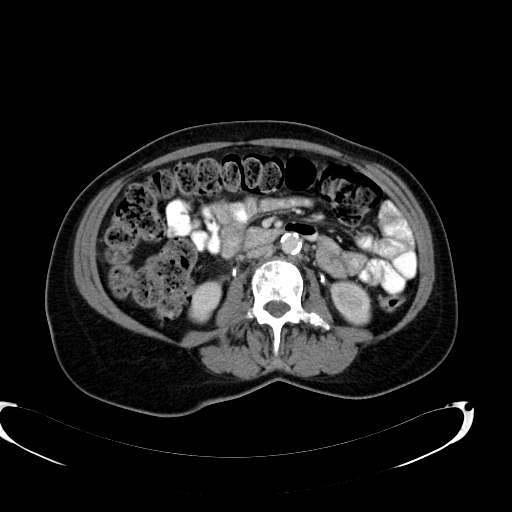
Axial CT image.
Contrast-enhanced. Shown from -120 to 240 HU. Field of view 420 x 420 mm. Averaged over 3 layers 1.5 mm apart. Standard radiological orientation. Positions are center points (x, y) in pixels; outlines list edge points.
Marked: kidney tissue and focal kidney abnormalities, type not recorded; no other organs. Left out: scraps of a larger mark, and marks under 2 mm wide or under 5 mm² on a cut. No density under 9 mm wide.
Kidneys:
Right kidney tissue: outline (207, 282) (217, 282) (221, 285) (221, 299) (219, 300) (215, 310) (212, 312) (211, 317) (206, 322) (204, 323) (195, 322) (190, 317) (191, 302) (193, 301) (193, 297) (196, 289) (200, 285), cut through its lower third. Left kidney tissue: outline (338, 282) (355, 283) (360, 285) (363, 289) (367, 291) (369, 298) (371, 299) (372, 306) (371, 321) (364, 325) (355, 325) (347, 321) (336, 310) (332, 299) (332, 288) (334, 283), cut through its lower third.
No focal abnormality is marked in either kidney on this image.